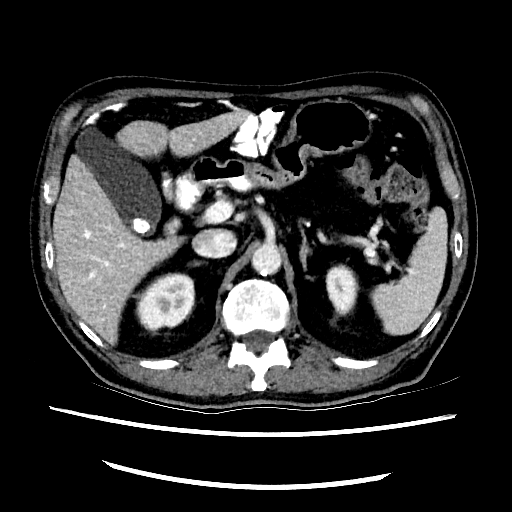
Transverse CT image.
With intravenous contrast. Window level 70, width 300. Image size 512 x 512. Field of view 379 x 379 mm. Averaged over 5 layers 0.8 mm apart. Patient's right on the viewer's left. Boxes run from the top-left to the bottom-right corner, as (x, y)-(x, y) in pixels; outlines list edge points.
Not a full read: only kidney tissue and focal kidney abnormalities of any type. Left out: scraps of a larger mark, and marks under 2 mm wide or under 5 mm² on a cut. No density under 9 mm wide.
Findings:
Right kidney tissue: outline (174, 274) (180, 274) (181, 276) (189, 277) (192, 280) (193, 288) (195, 289) (195, 304) (190, 310) (188, 316) (182, 322) (178, 323) (176, 326) (147, 328) (144, 324) (140, 322) (140, 318) (138, 315) (138, 305) (140, 297) (153, 282) (158, 280) (159, 278) (173, 276); the slice crosses its upper third. Left kidney tissue: outline (335, 266) (346, 266) (348, 269) (350, 269) (354, 274) (355, 281) (357, 282) (357, 296) (355, 297) (354, 305) (349, 312) (344, 313) (343, 315) (336, 312) (334, 305) (332, 304) (330, 297) (328, 296) (327, 290) (327, 274) (332, 267), cut through its upper third.
No focal abnormality is marked in either kidney on this image.